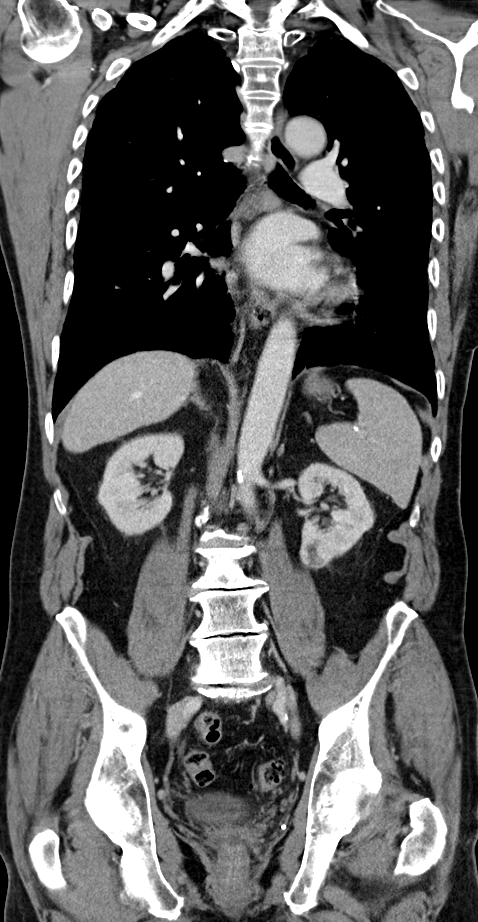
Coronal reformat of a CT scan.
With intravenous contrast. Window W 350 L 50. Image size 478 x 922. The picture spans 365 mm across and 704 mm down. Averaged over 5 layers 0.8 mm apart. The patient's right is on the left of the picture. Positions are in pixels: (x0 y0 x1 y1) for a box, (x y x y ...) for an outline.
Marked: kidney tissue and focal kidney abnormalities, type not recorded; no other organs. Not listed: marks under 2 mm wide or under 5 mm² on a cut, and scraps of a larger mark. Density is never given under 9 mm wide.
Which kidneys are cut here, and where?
Right kidney tissue: outline (162 433 176 434 181 437 183 449 180 459 176 466 173 469 168 470 158 466 155 463 156 456 153 453 152 453 140 464 134 466 134 471 142 488 140 498 143 501 149 501 161 494 165 488 170 492 172 498 170 509 163 520 153 528 141 534 126 534 114 524 109 517 107 511 99 501 100 487 104 479 105 470 107 468 110 458 126 442 140 436). Left kidney tissue: outline (315 462 328 464 340 469 357 480 365 493 368 503 375 517 371 528 362 536 359 541 351 549 336 557 332 556 332 545 320 539 312 539 303 544 302 543 303 525 307 520 316 519 317 524 322 530 327 530 332 522 333 511 335 509 344 509 346 507 344 496 336 488 330 485 327 485 324 488 323 492 315 499 310 506 304 503 299 491 299 479 303 470 310 464).
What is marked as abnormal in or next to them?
- The left kidney has an abnormality of 27 mm, medial part, at (299 537 334 571); average density 85 HU, hypodense to the adjacent parenchyma (125 HU).
The right kidney shows no marked abnormality here.